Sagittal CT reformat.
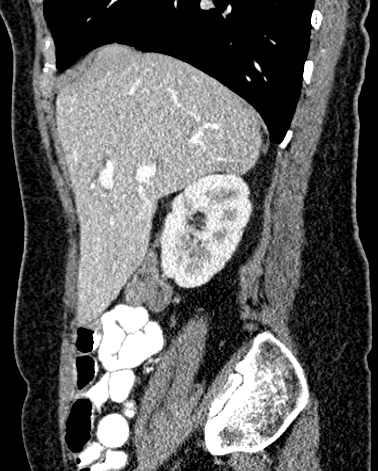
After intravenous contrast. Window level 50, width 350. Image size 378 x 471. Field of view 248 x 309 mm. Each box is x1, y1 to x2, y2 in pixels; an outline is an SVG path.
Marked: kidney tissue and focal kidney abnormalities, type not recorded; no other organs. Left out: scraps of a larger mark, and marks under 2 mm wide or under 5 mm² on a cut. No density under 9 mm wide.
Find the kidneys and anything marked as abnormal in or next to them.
Right kidney tissue: x1=159 y1=171 x2=254 y2=290.
No focal lesion is recorded in the right kidney on this cut.